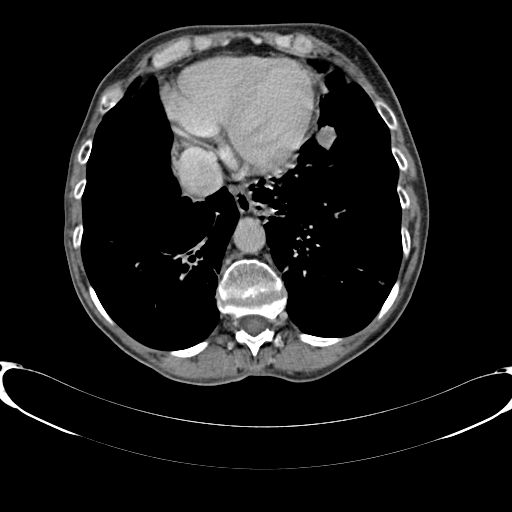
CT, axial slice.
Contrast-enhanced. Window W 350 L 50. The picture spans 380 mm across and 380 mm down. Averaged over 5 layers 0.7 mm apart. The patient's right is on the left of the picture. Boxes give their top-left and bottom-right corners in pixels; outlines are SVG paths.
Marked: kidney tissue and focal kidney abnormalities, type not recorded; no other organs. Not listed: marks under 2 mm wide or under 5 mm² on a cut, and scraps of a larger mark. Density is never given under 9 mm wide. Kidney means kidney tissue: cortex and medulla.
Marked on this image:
No kidney is on this slice, which lies less than 3 cm above the level of the kidneys.